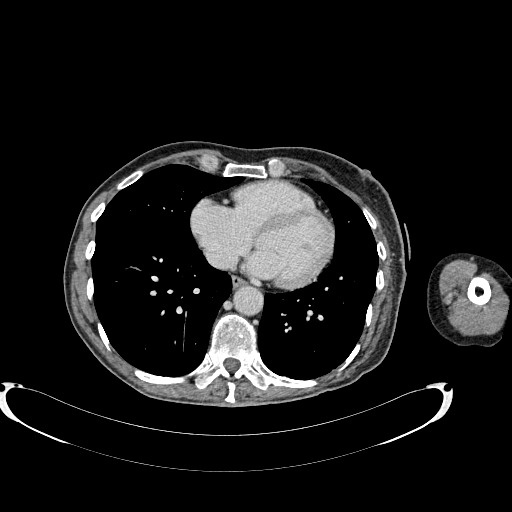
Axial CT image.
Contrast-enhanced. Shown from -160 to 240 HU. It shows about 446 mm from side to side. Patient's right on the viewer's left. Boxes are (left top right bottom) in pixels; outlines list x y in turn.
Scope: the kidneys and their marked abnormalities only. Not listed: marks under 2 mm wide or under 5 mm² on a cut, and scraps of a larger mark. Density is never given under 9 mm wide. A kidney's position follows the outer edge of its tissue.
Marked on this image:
This slice is roughly 9 cm above the level of the kidneys and shows no kidney.